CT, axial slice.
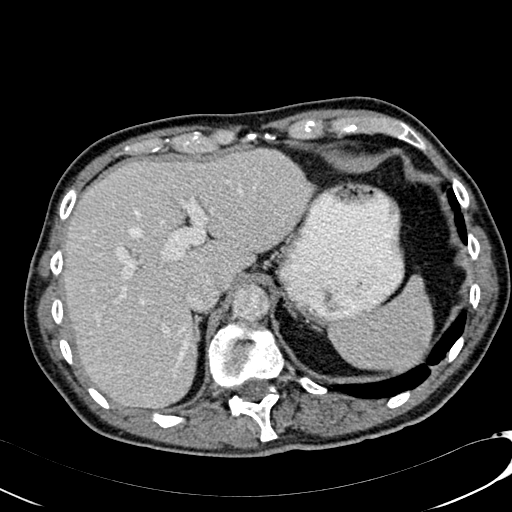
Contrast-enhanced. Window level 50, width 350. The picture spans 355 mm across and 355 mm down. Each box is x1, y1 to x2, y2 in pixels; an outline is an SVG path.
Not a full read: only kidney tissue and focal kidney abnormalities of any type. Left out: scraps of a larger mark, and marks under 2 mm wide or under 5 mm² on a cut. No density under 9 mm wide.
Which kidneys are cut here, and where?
No kidney is on this slice, which lies less than 3 cm above the level of the kidneys.
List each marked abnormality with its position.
None.